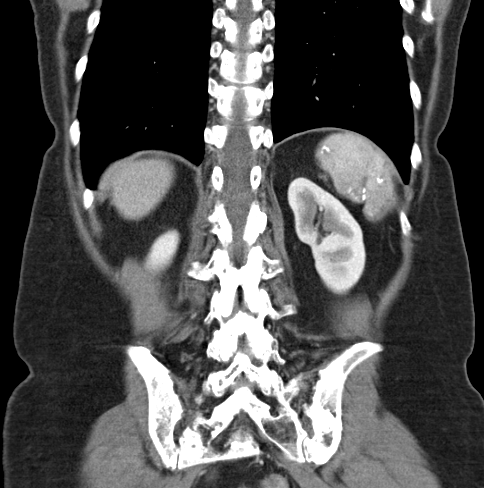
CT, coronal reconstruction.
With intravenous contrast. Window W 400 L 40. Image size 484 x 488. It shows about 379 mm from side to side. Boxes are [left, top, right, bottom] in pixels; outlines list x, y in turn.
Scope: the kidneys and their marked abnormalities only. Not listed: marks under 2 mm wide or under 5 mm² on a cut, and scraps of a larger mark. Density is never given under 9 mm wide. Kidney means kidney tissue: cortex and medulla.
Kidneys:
Right kidney tissue: outline [169, 233, 176, 234, 178, 238, 177, 246, 170, 259, 170, 261, 167, 266, 162, 269, 152, 269, 150, 268, 148, 257, 154, 245, 158, 239, 165, 234]. Left kidney tissue: outline [299, 177, 303, 177, 313, 182, 339, 201, 351, 215, 362, 232, 365, 249, 365, 266, 361, 275, 353, 286, 346, 291, 336, 291, 325, 283, 316, 267, 315, 257, 311, 248, 297, 234, 298, 231, 296, 228, 294, 213, 289, 205, 288, 191, 291, 183].
No focal abnormality is marked in either kidney on this image.